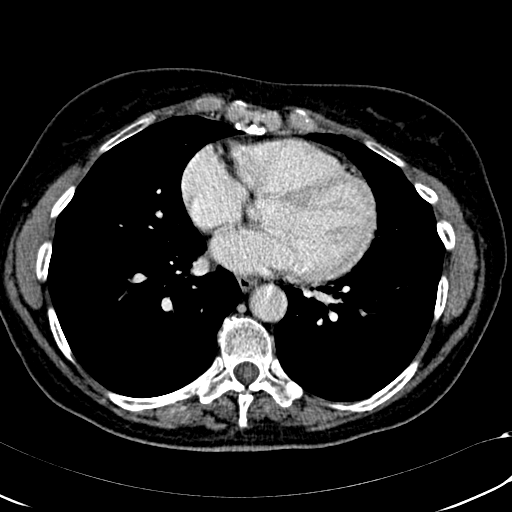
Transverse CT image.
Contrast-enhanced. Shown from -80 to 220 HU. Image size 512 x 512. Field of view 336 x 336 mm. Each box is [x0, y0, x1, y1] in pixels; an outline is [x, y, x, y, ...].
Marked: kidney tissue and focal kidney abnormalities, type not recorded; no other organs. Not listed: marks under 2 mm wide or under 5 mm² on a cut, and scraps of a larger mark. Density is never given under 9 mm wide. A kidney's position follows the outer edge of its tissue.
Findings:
No kidney is on this slice, which lies roughly 10 cm above the level of the kidneys.